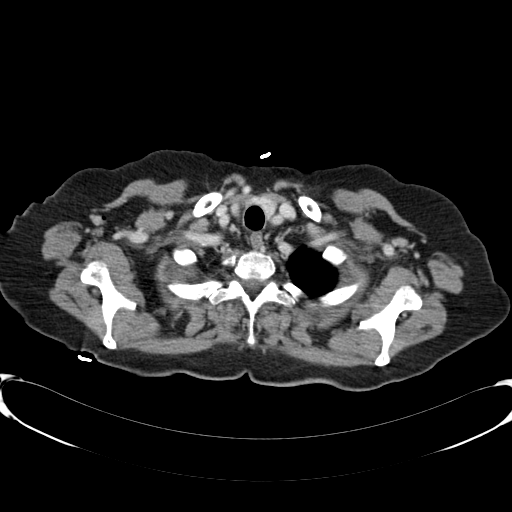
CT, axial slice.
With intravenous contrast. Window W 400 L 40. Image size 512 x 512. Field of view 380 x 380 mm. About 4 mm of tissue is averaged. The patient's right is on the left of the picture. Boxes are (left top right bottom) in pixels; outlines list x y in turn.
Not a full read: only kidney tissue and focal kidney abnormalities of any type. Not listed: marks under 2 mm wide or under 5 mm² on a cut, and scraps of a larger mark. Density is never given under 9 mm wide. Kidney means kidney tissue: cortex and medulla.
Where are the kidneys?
No kidney is on this slice, which lies about 29 cm above the level of the kidney.
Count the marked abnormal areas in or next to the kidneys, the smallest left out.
None.